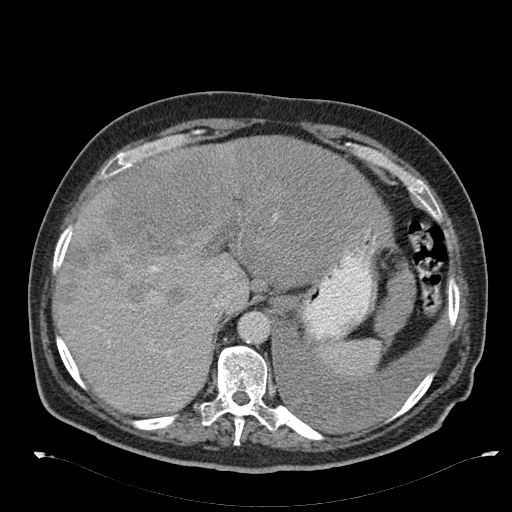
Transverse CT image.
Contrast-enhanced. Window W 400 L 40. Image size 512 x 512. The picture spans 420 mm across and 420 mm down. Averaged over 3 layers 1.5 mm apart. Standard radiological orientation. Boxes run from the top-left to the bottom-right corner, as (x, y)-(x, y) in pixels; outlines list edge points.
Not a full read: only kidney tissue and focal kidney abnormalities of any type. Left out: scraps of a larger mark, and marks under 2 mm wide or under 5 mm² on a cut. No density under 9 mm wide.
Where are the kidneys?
No kidney is on this slice, which lies about 4 cm above the level of the kidneys.
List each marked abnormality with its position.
None.